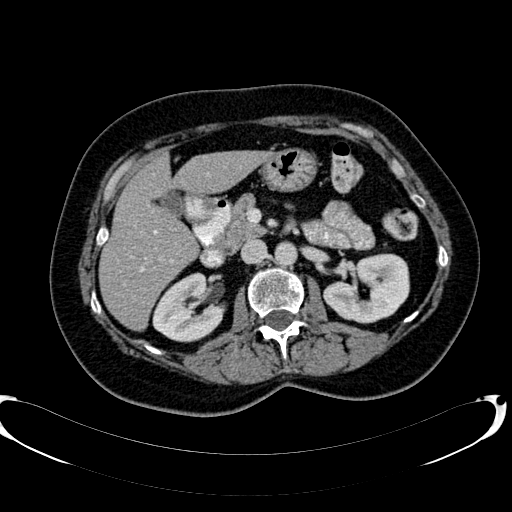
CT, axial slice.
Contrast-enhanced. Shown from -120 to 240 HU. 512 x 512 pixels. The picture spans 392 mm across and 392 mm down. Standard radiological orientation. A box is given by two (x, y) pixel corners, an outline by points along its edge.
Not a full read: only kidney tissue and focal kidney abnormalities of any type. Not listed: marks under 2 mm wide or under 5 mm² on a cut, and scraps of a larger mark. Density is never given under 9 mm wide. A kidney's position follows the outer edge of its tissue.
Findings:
The right renal parenchyma is at (152, 271)-(228, 343), at the level of its mid portion. Left kidney tissue: (322, 253)-(411, 325).
No focal abnormality is marked in either kidney on this image.